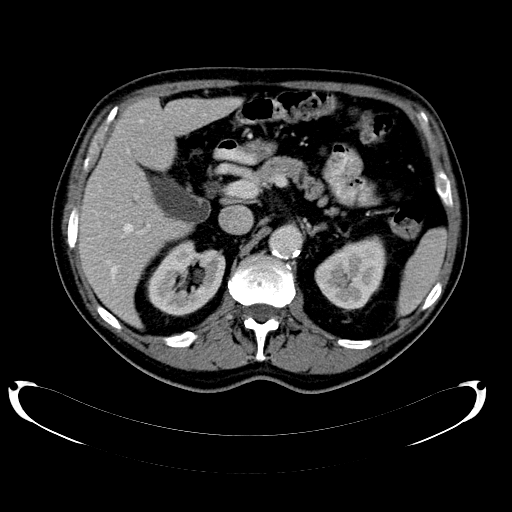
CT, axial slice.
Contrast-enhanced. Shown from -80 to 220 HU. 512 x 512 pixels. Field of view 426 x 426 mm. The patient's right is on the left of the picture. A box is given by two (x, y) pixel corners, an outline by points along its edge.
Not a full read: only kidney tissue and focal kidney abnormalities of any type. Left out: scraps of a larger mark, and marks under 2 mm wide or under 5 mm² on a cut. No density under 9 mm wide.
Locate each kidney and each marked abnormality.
Right kidney tissue: (146, 239)-(228, 317). Left kidney (313, 237)-(388, 312).
No focal abnormality is marked in either kidney on this image.